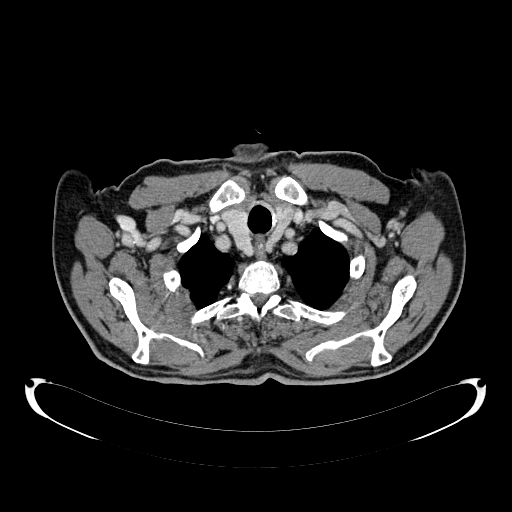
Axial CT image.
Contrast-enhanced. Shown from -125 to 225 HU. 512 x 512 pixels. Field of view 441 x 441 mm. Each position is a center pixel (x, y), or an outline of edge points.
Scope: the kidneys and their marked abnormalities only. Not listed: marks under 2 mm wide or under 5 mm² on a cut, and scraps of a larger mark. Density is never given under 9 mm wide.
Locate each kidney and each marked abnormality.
The slice lies above the level of the kidneys, by about 25 cm; no kidney tissue is cut.